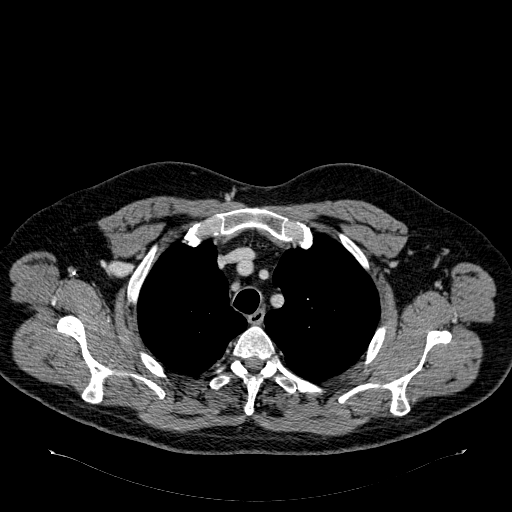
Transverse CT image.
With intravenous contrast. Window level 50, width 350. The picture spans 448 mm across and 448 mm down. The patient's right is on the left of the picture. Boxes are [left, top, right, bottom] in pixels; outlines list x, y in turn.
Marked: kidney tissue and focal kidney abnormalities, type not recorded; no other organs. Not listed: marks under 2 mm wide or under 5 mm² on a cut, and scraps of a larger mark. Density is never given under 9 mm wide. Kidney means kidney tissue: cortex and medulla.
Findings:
This slice is about 24 cm above the level of the kidneys and shows no kidney.